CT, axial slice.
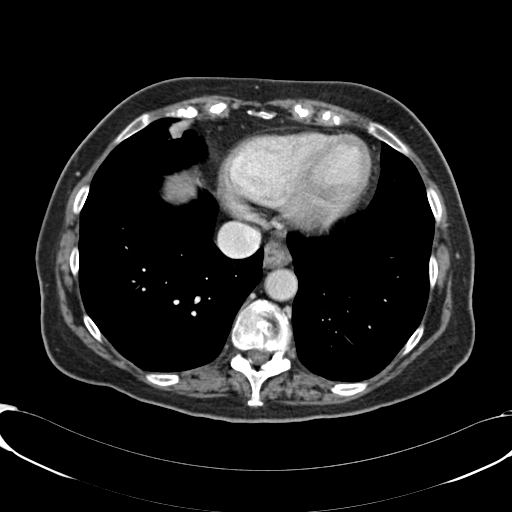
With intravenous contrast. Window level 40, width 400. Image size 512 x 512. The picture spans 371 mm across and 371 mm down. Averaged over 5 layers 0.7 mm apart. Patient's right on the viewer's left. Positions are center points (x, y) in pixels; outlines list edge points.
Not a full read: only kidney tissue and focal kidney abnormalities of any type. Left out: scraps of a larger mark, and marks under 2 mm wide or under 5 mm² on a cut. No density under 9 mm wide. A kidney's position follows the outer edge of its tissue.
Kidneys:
No kidney is on this slice, which lies roughly 4 cm above the level of the kidneys.